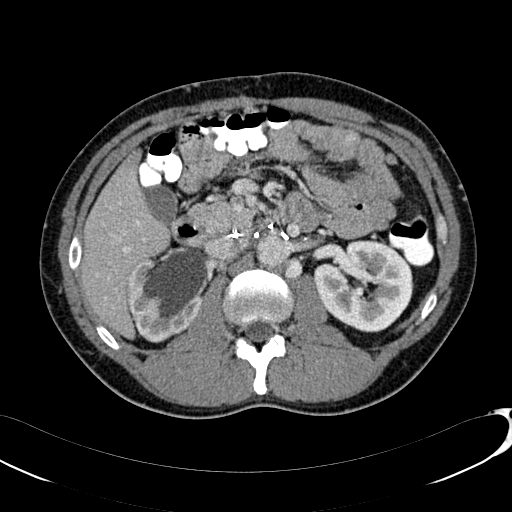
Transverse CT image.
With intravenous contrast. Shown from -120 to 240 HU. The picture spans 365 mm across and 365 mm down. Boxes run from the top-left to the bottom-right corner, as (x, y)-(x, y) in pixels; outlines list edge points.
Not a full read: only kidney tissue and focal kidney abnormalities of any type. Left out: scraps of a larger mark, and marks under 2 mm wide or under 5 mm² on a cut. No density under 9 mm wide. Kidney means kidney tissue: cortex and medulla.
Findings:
Right kidney tissue: (126, 258)-(203, 344), cut through its mid portion. Left kidney (312, 239)-(414, 333); the slice crosses its mid portion.
No focal abnormality is marked in either kidney on this image.